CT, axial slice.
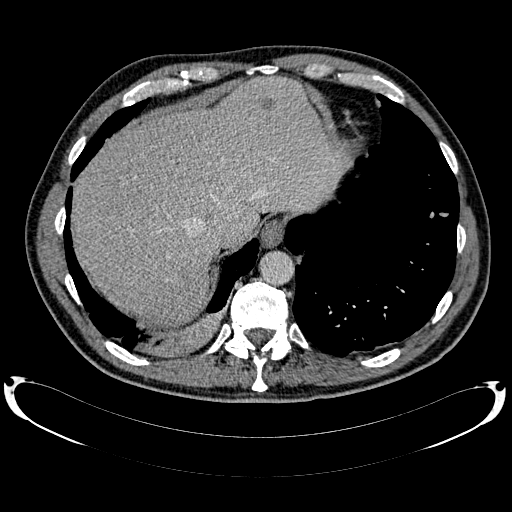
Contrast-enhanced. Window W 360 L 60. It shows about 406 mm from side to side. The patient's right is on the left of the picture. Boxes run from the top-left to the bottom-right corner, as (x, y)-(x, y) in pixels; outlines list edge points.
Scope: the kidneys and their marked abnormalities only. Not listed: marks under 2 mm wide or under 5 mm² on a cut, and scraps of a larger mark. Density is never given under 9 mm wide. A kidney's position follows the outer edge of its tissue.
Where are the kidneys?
No kidney is on this slice, which lies about 4 cm above the level of the kidneys.
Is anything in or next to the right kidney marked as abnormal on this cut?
No.
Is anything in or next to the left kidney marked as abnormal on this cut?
No.